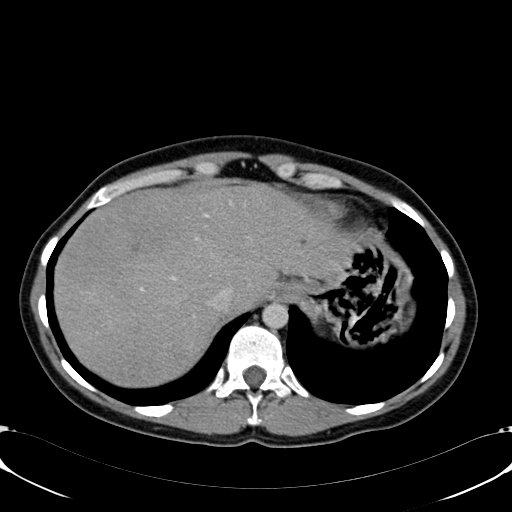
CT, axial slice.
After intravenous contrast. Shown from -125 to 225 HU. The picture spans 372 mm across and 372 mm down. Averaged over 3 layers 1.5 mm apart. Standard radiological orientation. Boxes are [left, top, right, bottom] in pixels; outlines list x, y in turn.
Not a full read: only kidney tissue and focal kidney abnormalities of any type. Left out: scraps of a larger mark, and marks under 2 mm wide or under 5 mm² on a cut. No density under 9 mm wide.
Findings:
No kidney is on this slice, which lies less than 3 cm above the level of the kidneys.